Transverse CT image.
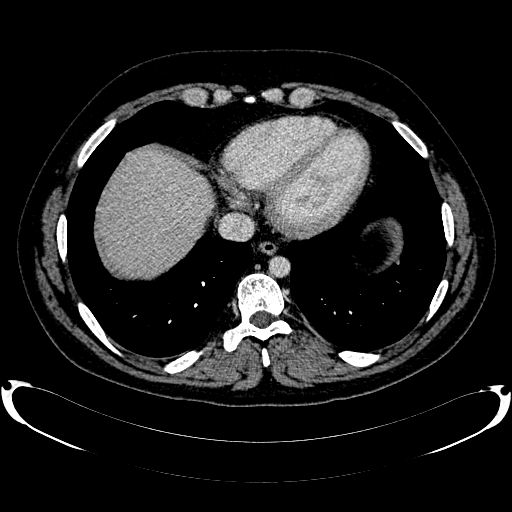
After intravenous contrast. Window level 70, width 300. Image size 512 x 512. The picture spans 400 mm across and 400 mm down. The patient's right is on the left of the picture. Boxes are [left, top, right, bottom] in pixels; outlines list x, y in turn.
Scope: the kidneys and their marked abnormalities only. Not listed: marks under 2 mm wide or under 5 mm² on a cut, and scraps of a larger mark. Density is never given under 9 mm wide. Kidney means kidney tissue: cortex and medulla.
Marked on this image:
No kidney is on this slice, which lies about 9 cm above the level of the kidneys.